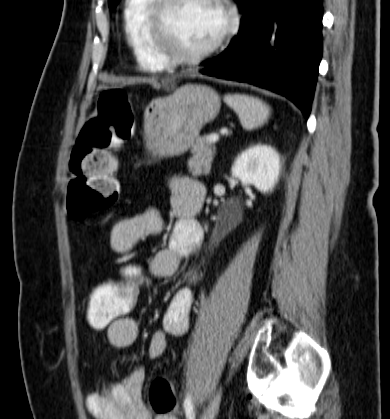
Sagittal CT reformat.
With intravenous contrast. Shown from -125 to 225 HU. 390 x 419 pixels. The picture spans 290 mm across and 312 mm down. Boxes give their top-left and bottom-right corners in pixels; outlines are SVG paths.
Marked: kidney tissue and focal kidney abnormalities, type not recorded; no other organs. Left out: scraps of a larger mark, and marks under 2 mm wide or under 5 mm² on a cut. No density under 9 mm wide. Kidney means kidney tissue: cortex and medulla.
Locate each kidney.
Left kidney tissue: x1=229 y1=141 x2=282 y2=194.
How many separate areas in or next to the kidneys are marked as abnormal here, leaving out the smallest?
None.
No focal lesion is recorded in the left kidney on this cut.